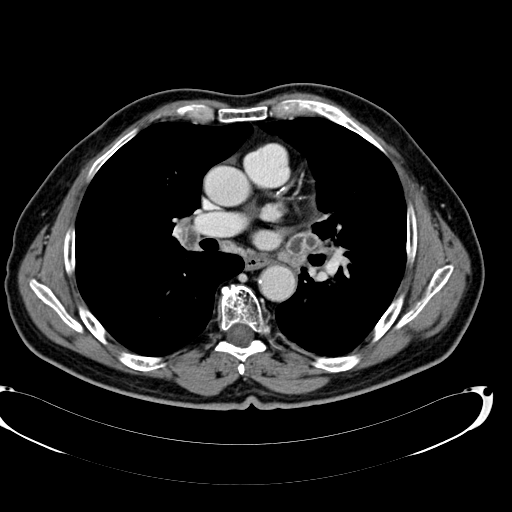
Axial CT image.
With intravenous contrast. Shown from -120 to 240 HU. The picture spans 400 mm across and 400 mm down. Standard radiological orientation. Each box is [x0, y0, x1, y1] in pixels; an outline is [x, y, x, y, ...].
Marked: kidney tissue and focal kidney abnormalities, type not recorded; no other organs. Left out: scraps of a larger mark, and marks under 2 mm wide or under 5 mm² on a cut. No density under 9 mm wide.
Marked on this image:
The slice lies above the level of the kidney, by roughly 16 cm; no kidney tissue is cut.